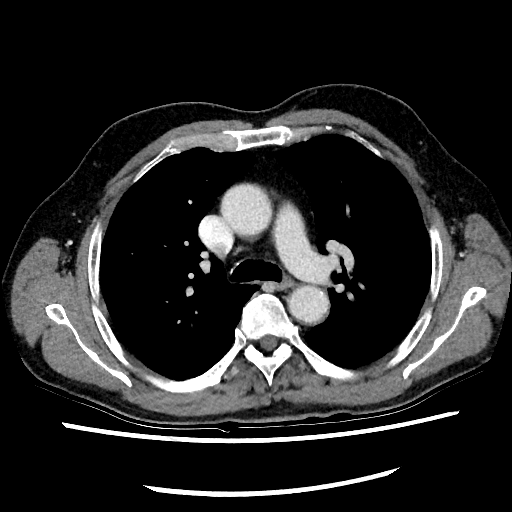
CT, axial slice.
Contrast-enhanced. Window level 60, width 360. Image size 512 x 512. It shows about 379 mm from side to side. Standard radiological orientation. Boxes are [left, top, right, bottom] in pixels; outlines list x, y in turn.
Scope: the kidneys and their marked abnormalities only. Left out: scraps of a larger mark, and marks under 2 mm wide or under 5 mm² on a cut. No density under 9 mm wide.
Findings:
No kidney is on this slice, which lies about 18 cm above the level of the kidneys.